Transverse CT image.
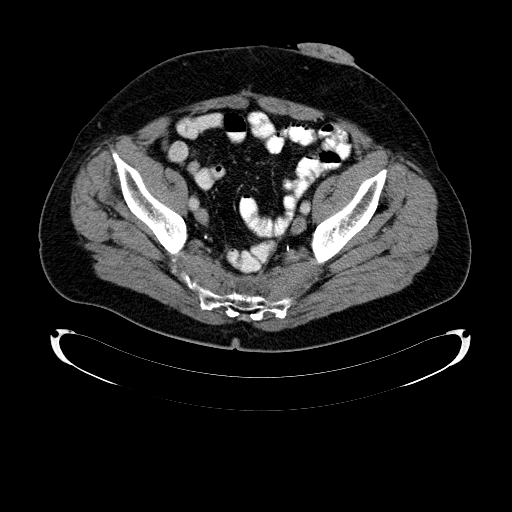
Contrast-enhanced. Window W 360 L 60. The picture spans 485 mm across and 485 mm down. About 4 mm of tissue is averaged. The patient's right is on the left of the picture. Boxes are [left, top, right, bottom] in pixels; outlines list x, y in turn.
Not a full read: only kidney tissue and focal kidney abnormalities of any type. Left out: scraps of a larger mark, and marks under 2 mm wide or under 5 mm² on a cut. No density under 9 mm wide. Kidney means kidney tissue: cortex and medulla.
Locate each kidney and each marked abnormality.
This slice is about 10 cm below the level of the kidneys and shows no kidney.